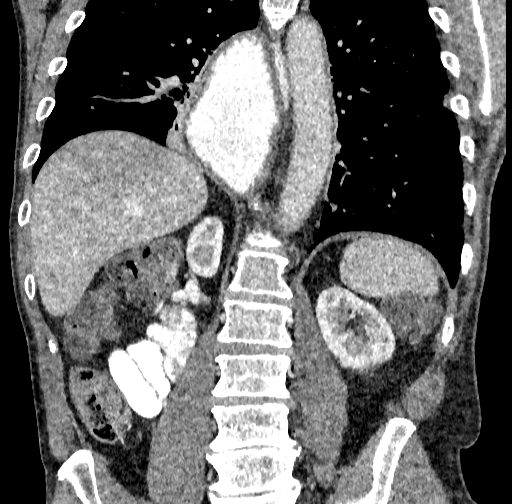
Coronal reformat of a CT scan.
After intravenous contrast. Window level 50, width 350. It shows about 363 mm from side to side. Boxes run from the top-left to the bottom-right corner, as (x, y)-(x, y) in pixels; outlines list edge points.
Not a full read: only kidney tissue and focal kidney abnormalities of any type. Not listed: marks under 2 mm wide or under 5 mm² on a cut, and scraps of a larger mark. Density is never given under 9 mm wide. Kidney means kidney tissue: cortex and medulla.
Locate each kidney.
The right renal parenchyma is at (185, 216)-(226, 278). Left kidney (314, 283)-(397, 372).
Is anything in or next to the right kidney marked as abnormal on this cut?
No. No focal lesion is recorded in the right kidney on this cut.
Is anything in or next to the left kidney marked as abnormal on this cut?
No. The left kidney shows no marked focal lesion here.